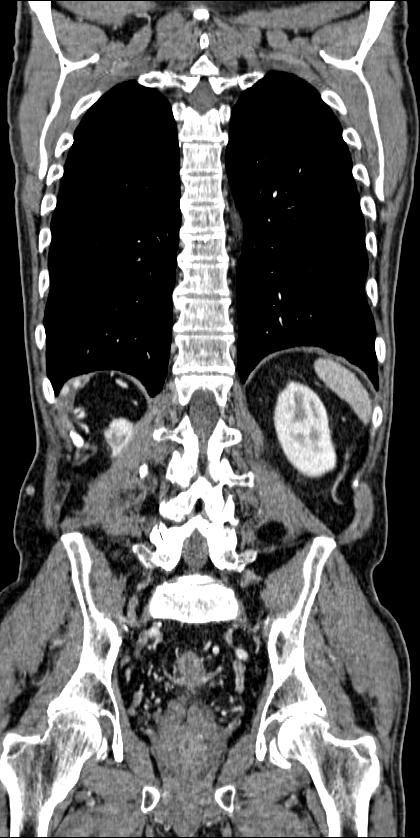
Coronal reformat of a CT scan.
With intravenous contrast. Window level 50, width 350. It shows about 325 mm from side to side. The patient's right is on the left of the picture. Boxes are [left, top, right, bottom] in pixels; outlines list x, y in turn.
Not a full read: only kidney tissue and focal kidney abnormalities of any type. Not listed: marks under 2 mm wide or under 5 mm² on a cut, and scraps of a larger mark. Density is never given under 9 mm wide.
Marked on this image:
The right kidney is not seen on this cut. Left kidney tissue: outline [290, 382, 301, 382, 311, 388, 320, 398, 329, 417, 329, 428, 335, 450, 336, 464, 331, 471, 328, 471, 322, 475, 304, 475, 299, 471, 290, 462, 283, 451, 281, 443, 278, 440, 276, 426, 274, 424, 274, 410, 276, 408, 278, 396].
No focal abnormality is marked in the left kidney on this image.